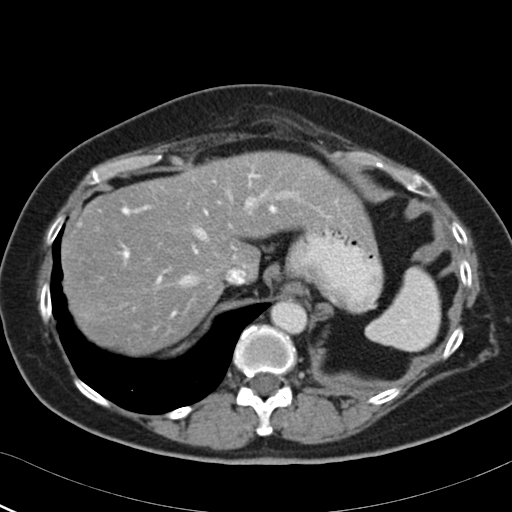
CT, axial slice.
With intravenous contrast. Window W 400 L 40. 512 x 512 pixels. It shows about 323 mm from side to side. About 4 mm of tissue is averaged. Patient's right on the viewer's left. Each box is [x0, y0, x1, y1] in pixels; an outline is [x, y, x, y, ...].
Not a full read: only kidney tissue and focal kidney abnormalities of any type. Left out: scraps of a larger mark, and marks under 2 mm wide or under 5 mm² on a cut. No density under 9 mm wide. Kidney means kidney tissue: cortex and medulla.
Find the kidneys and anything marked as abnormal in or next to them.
This slice is roughly 3 cm above the level of the kidneys and shows no kidney.